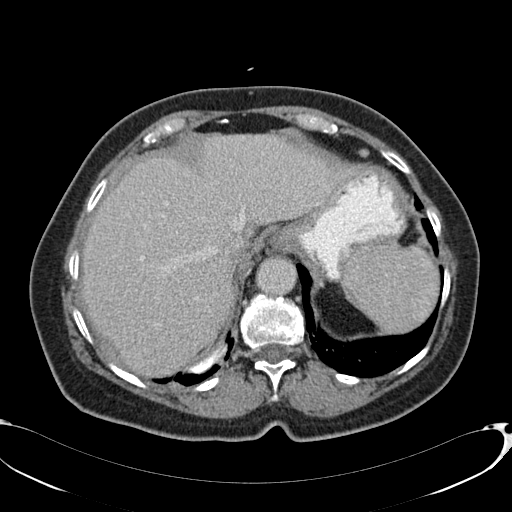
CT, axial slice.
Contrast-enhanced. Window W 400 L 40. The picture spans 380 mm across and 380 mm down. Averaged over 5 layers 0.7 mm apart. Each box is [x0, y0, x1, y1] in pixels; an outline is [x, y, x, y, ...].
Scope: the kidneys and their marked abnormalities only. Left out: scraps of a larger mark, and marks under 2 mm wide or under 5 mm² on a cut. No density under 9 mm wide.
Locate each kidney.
No kidney is on this slice, which lies about 4 cm above the level of the kidneys.
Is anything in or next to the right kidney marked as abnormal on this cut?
No.
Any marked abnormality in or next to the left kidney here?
No.